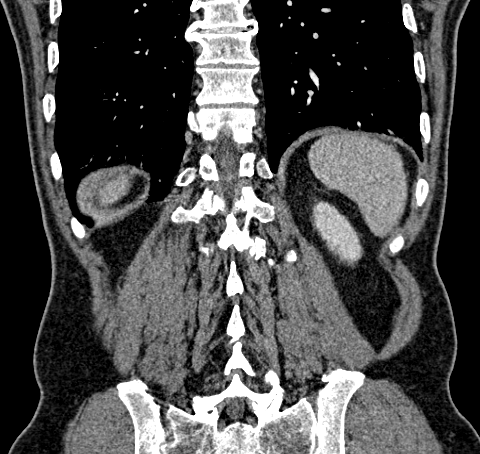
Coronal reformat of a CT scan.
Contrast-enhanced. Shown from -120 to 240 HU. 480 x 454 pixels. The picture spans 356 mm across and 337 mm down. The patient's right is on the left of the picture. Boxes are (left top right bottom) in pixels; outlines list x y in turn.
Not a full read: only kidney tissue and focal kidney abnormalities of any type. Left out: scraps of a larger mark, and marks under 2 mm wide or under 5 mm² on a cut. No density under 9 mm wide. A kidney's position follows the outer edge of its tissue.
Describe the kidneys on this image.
No right kidney on this image. Left kidney tissue: outline (321 204 326 204 344 216 351 225 353 231 362 244 361 255 357 257 356 260 352 263 340 261 327 248 325 242 322 240 321 234 319 232 314 217 315 209).
The left kidney shows no marked focal lesion here.